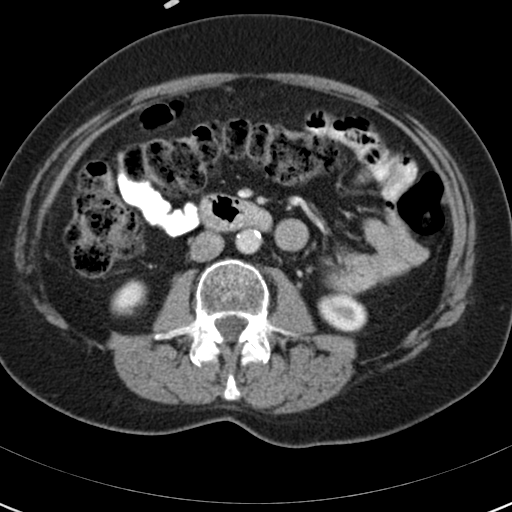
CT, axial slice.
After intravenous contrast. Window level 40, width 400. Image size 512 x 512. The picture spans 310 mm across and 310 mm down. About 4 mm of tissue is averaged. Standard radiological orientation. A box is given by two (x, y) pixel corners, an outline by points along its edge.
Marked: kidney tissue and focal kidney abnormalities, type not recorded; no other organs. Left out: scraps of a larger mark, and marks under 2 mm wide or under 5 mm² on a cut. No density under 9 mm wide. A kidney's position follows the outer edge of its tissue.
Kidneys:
Right kidney tissue: (114, 282)-(146, 312), at the level of its lower pole. Left kidney (319, 295)-(368, 332), at the level of its lower pole.
No focal abnormality is recorded in either kidney on this cut.